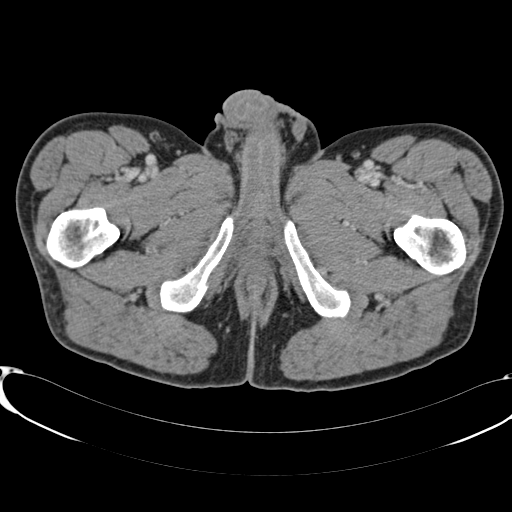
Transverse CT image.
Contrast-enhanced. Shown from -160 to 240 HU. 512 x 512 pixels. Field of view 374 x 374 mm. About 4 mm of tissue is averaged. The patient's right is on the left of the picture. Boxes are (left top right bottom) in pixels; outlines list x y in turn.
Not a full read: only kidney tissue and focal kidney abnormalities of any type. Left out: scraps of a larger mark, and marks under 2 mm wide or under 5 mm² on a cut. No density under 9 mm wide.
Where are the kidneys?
The slice lies below the level of the kidneys, by roughly 25 cm; no kidney tissue is cut.
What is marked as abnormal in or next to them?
None.